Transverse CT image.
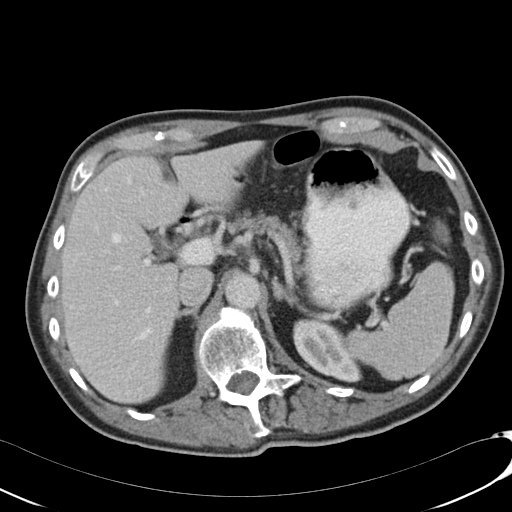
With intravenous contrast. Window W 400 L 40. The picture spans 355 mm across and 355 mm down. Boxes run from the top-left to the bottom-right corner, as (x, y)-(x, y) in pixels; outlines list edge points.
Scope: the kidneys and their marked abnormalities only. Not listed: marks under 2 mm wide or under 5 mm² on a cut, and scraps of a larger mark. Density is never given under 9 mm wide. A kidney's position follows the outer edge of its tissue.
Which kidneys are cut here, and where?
The right kidney ends at about this level. Left kidney tissue: outline (302, 321) (328, 325) (340, 334) (342, 340) (349, 349) (351, 355) (358, 365) (360, 375) (359, 378) (356, 379) (358, 381) (349, 382) (339, 380) (337, 379) (337, 376) (324, 375) (301, 356) (296, 347) (294, 333) (295, 328), at the level of its upper pole.
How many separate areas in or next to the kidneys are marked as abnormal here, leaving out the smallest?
None.
The left kidney shows no marked abnormality here.